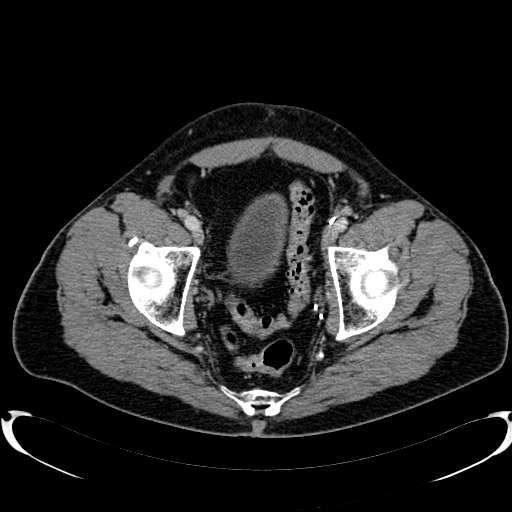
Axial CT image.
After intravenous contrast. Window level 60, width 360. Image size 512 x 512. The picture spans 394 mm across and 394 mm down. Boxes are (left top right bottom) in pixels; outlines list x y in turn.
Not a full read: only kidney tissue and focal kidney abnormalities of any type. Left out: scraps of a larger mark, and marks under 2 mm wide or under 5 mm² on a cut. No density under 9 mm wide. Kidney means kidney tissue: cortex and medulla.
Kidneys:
This slice is roughly 15 cm below the level of the kidneys and shows no kidney.